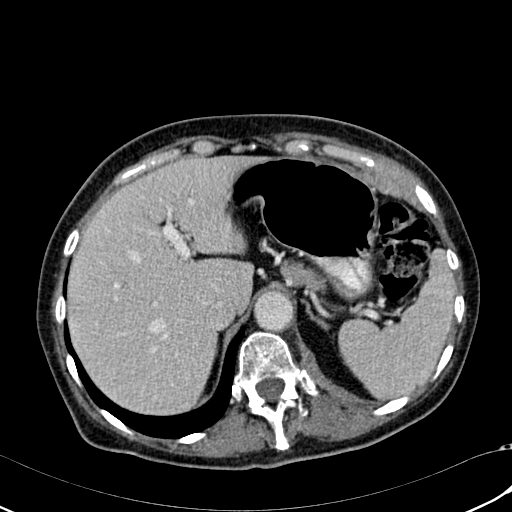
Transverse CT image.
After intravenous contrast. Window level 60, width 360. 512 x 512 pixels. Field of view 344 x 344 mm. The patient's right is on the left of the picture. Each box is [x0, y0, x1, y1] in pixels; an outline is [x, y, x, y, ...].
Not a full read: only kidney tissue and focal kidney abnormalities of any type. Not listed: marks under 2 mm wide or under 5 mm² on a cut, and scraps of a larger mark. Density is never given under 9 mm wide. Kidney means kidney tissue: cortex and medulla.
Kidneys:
No kidney is on this slice, which lies less than 3 cm above the level of the kidneys.